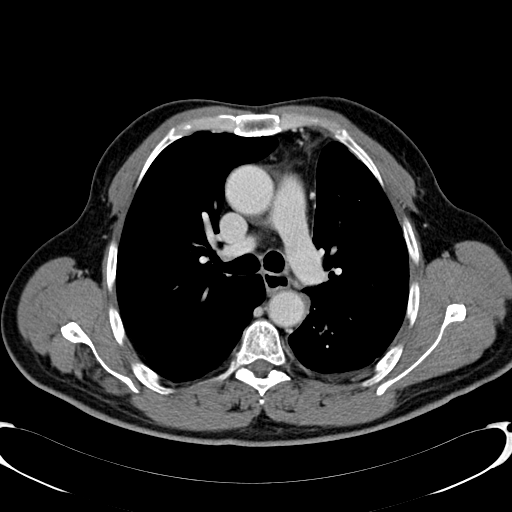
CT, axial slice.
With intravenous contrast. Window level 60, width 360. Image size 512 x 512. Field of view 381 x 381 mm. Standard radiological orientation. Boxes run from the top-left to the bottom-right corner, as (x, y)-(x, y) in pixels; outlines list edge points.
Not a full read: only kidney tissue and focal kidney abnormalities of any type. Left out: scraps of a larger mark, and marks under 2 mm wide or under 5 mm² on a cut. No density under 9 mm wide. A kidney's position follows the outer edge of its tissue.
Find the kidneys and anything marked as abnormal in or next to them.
The slice lies above the level of the kidneys, by roughly 18 cm; no kidney tissue is cut.